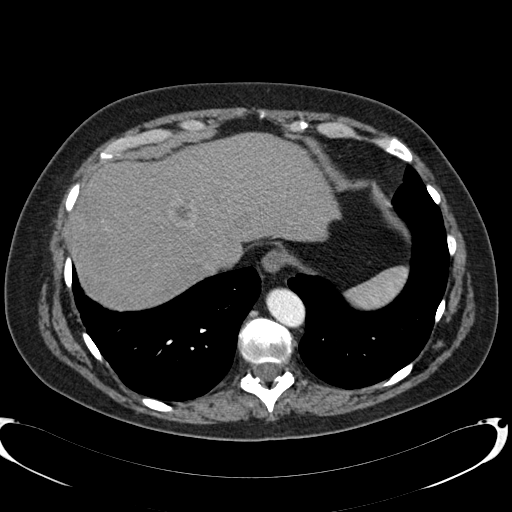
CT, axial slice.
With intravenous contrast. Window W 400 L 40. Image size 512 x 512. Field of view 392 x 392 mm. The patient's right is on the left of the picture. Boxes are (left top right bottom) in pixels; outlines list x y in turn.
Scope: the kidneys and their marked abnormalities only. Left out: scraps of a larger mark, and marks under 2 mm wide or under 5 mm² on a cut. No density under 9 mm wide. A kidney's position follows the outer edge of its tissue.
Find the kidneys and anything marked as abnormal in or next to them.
This slice is about 6 cm above the level of the kidneys and shows no kidney.